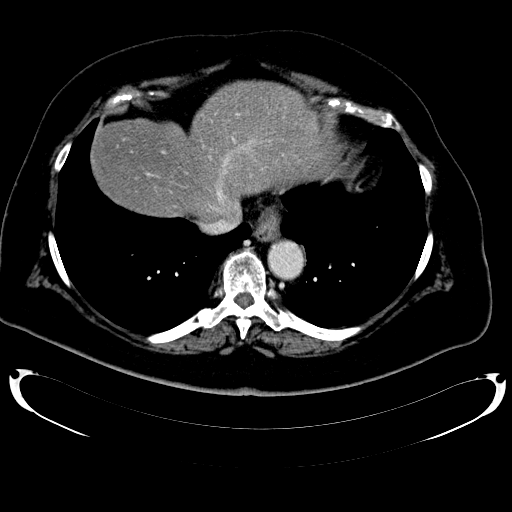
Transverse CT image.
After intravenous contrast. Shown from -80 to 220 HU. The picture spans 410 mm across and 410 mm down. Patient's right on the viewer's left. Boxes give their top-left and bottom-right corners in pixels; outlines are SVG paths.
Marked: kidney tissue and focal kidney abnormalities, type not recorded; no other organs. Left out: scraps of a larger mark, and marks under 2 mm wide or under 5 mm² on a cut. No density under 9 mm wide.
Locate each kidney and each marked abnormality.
No kidney is on this slice, which lies about 10 cm above the level of the kidney.